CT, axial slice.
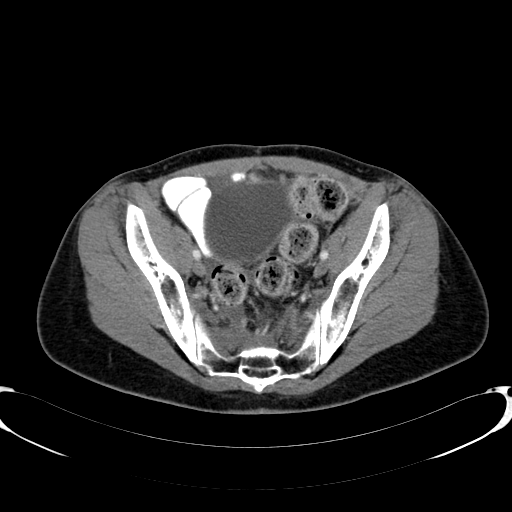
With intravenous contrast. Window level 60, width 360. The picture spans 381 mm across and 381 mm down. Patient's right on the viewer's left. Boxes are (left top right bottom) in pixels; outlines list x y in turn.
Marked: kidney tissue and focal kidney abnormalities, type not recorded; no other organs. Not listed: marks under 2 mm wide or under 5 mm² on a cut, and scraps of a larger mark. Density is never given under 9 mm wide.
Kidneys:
No kidney is on this slice, which lies about 9 cm below the level of the kidneys.